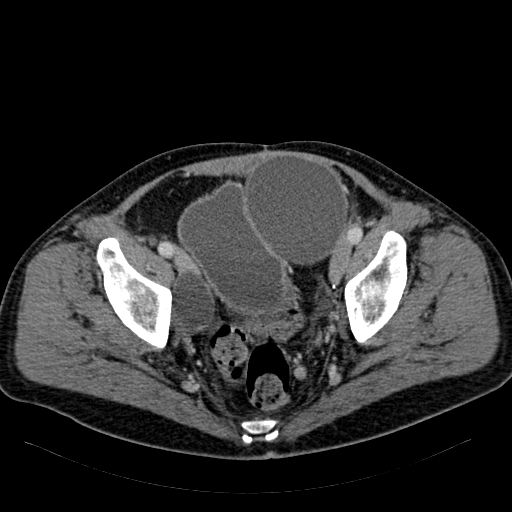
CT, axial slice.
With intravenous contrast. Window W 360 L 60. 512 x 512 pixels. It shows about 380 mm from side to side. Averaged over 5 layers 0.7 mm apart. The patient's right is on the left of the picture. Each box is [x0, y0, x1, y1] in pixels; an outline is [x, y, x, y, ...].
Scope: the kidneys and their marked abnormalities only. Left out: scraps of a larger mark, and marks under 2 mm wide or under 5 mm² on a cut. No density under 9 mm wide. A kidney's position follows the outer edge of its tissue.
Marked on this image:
No kidney is on this slice, which lies about 12 cm below the level of the kidneys.